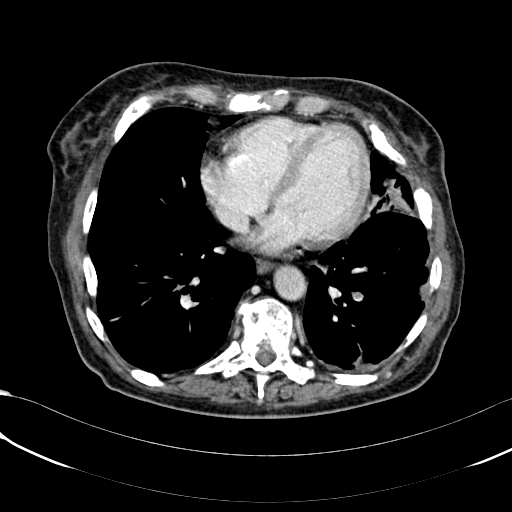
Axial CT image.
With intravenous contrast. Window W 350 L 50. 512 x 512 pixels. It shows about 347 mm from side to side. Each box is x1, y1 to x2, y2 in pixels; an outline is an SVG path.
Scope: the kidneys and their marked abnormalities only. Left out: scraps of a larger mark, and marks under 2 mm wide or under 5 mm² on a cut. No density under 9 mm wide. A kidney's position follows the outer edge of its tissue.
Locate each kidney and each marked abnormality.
The slice lies above the level of the kidneys, by about 6 cm; no kidney tissue is cut.